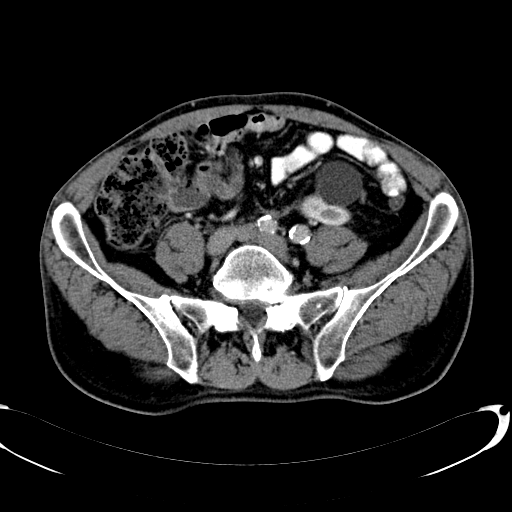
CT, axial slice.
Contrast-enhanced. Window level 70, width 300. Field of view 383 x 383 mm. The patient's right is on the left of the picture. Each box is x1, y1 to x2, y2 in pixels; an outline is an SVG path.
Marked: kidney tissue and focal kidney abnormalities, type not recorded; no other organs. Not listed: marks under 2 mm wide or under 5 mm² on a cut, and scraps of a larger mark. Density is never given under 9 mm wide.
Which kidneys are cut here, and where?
No right kidney on this image. The left renal parenchyma is at x1=301 y1=198 x2=350 y2=227, cut through its lower pole.
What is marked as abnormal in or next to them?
No focal abnormality is marked in the left kidney on this image.